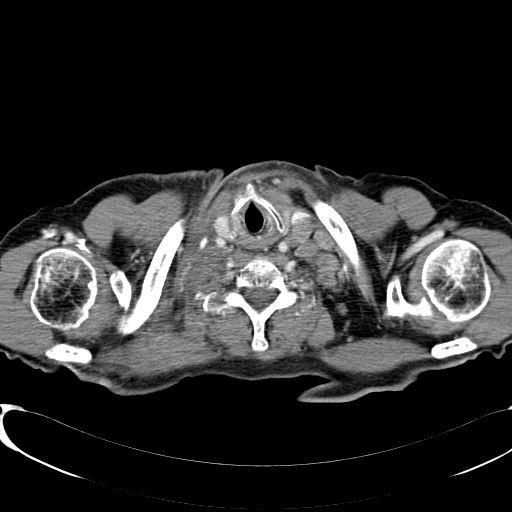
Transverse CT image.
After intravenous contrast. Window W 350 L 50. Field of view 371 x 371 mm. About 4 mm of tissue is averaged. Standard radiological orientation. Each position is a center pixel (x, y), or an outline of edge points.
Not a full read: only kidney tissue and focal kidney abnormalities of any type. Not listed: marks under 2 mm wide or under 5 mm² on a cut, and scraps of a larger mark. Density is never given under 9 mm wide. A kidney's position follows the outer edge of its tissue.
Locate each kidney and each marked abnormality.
No kidney is on this slice, which lies about 25 cm above the level of the kidneys.